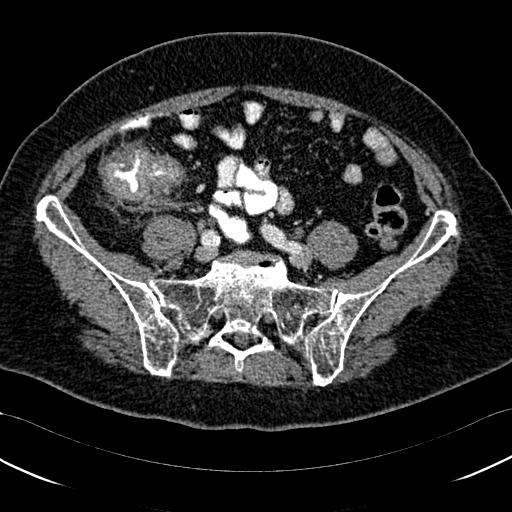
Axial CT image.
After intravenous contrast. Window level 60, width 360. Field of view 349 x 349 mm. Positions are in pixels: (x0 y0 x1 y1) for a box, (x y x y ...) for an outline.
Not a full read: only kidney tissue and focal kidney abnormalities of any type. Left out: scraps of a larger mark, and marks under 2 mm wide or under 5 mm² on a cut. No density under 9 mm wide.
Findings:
The slice lies below the level of the kidneys, by about 6 cm; no kidney tissue is cut.